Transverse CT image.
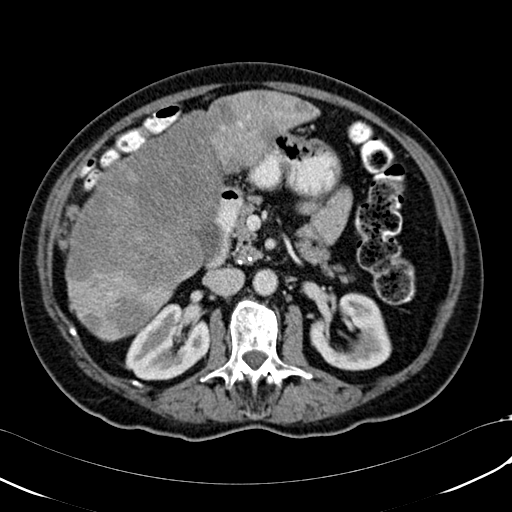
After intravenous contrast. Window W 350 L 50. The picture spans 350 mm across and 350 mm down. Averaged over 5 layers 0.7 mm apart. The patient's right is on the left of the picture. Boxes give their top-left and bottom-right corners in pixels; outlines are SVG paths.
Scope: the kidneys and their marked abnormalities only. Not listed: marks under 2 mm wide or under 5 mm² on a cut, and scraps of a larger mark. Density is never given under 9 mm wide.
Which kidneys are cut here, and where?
Right kidney tissue: x1=125 y1=303 x2=212 y2=382, at the level of its mid portion. Left kidney tissue: x1=309 y1=290 x2=393 y2=372.
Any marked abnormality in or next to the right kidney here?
No. No focal abnormality is marked in the right kidney on this image.
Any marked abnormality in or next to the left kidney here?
No. The left kidney shows no marked abnormality here.